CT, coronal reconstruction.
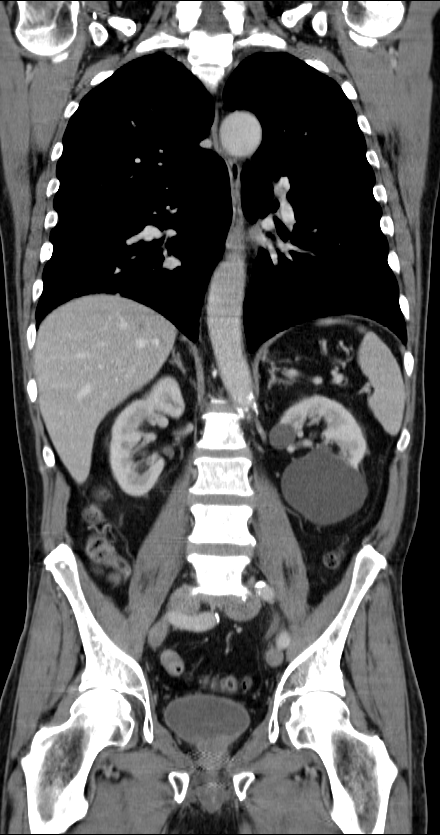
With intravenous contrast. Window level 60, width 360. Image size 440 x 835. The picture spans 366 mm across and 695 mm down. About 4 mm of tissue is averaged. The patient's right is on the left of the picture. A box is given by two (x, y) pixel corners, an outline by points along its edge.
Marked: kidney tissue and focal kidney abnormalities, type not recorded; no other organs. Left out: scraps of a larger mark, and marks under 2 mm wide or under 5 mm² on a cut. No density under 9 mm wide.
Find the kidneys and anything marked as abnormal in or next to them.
Right kidney tissue: (107, 374)-(187, 498). Left kidney tissue: outline (315, 395) (329, 398) (342, 404) (354, 416) (361, 428) (365, 439) (366, 451) (360, 464) (359, 471) (356, 471) (342, 458) (343, 456) (341, 454) (340, 448) (329, 440) (327, 423) (324, 419) (320, 417) (316, 420) (308, 419) (306, 422) (301, 423) (296, 428) (293, 428) (290, 424) (278, 423) (284, 413) (296, 402) (305, 397) (311, 397).
The left kidney has an abnormality of 25 x 21 mm, medial part, at (267, 423)-(297, 452); average density 15 HU, close to water in density. 74 x 67 mm abnormality of the left kidney, outline (322, 445) (329, 446) (333, 452) (342, 454) (343, 458) (349, 462) (367, 480) (369, 492) (364, 502) (364, 505) (357, 512) (336, 524) (317, 526) (313, 525) (305, 519) (285, 501) (281, 491) (281, 479) (285, 469) (288, 464) (293, 460) (293, 458) (300, 458) (302, 456) (306, 456) (312, 449); about 5 HU inside, close to water in density, hypodense to the adjacent parenchyma (85 HU).
No abnormality is recorded in the right kidney on this cut.
Summary: two marked abnormalities, the largest 74 x 67 mm on the left.